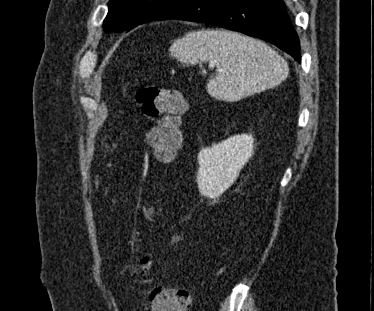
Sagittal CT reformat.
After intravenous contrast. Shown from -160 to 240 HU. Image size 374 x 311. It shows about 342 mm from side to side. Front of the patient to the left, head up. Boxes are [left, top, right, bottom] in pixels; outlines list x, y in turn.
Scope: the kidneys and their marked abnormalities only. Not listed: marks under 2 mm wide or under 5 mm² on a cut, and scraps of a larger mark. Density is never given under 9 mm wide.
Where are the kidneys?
Left kidney tissue: outline [244, 132, 251, 132, 254, 136, 253, 144, 255, 147, 250, 161, 243, 168, 242, 172, 229, 190, 227, 190, 217, 198, 207, 198, 202, 196, 200, 194, 201, 192, 199, 191, 199, 185, 197, 181, 199, 174, 199, 150, 215, 145, 228, 139, 233, 135].
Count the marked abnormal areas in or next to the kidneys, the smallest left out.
None.
No focal abnormality is marked in the left kidney on this image.